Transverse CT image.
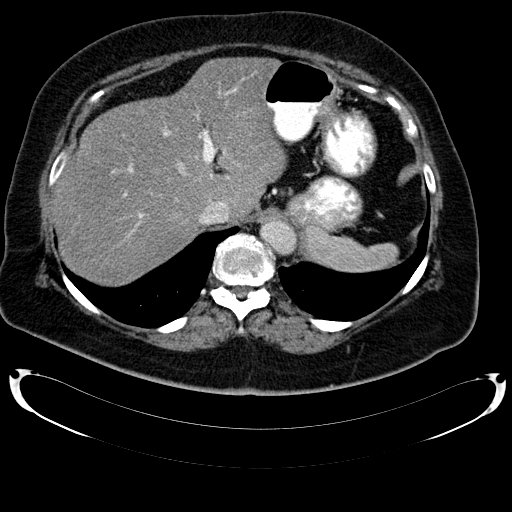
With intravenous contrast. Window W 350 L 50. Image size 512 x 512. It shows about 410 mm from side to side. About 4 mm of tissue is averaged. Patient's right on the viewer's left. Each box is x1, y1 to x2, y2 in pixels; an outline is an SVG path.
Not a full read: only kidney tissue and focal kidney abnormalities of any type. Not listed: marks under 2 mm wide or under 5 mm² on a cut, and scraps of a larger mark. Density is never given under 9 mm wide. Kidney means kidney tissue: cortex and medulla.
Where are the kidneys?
The slice lies above the level of the kidney, by roughly 6 cm; no kidney tissue is cut.
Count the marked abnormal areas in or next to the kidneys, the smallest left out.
None.